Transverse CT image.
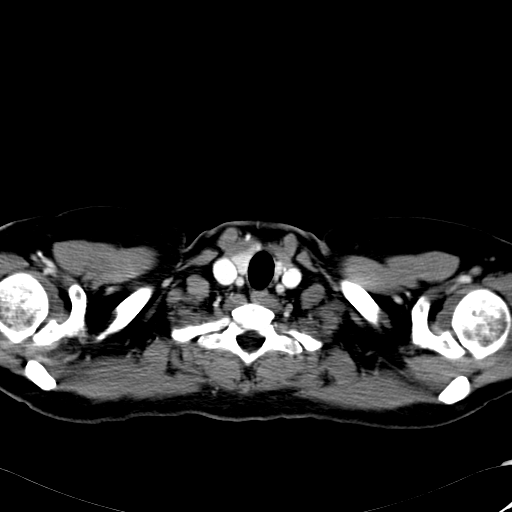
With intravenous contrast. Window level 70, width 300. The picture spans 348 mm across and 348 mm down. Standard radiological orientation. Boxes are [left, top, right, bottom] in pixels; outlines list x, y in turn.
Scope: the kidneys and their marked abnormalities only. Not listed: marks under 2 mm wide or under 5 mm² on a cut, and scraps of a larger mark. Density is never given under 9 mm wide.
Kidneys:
This slice is about 26 cm above the level of the kidneys and shows no kidney.